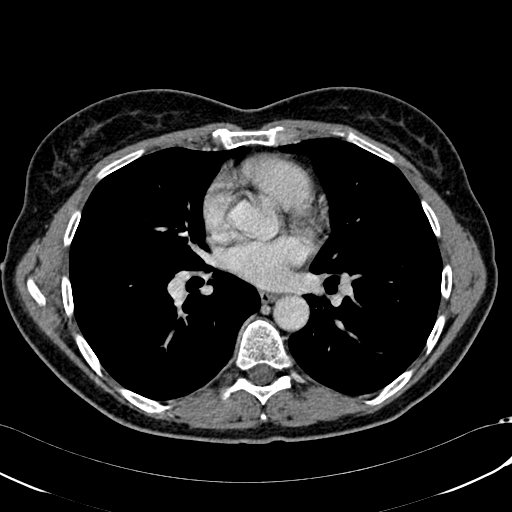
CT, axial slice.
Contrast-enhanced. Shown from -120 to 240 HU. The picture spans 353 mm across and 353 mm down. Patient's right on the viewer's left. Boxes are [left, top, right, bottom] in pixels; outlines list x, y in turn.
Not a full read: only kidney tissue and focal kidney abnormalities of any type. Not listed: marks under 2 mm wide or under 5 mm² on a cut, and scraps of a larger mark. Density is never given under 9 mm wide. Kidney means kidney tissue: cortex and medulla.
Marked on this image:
No kidney is on this slice, which lies about 12 cm above the level of the kidneys.